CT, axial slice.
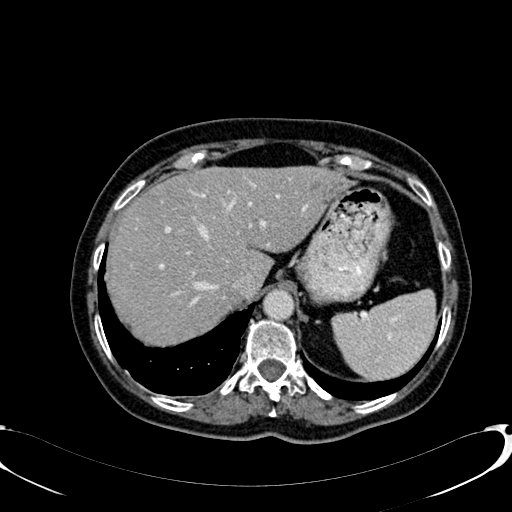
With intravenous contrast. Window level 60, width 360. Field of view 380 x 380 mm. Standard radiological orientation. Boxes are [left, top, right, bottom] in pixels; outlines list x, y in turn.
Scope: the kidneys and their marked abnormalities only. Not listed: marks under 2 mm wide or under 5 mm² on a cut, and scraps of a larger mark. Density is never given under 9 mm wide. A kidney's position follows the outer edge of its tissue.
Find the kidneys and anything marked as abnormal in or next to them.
This slice is less than 3 cm above the level of the kidneys and shows no kidney.